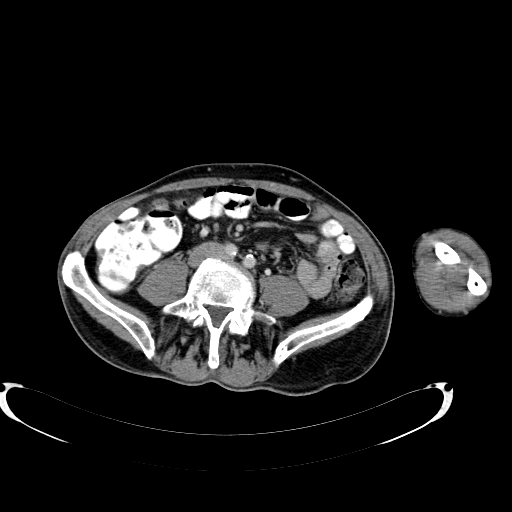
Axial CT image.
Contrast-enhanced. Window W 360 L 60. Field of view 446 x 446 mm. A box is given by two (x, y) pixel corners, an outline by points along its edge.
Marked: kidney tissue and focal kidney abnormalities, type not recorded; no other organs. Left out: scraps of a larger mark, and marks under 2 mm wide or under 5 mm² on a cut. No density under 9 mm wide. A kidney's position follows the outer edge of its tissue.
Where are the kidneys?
The slice lies below the level of the kidneys, by roughly 3 cm; no kidney tissue is cut.
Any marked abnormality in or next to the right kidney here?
No.
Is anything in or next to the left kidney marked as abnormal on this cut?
No.